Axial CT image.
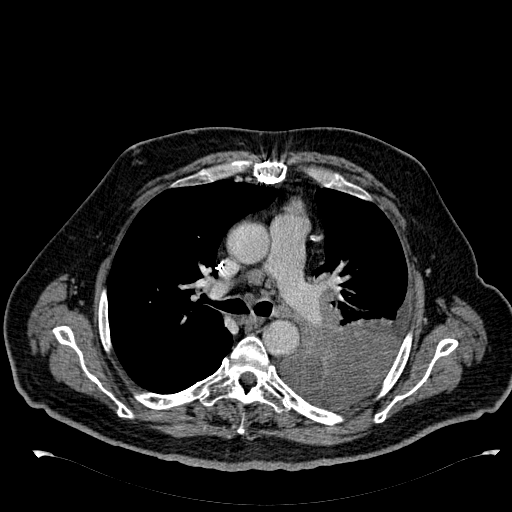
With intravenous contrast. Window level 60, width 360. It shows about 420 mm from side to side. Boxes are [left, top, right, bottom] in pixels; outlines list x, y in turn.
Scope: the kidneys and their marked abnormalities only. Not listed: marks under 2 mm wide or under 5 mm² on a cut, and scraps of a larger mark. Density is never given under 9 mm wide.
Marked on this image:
The slice lies above the level of the kidneys, by roughly 18 cm; no kidney tissue is cut.